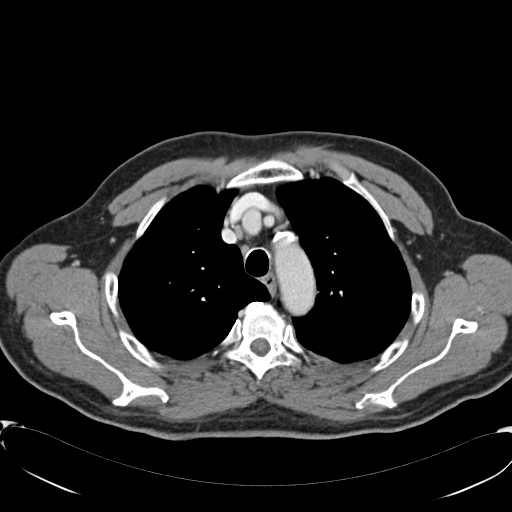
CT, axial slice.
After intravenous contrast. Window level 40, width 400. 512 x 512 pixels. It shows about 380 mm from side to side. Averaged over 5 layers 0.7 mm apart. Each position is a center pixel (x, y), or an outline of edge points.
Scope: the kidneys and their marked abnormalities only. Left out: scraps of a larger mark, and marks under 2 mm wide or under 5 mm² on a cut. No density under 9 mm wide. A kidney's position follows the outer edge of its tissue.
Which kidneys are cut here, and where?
The slice lies above the level of the kidney, by about 21 cm; no kidney tissue is cut.
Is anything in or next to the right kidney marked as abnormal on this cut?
No.
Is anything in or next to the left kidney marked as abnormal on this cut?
No.